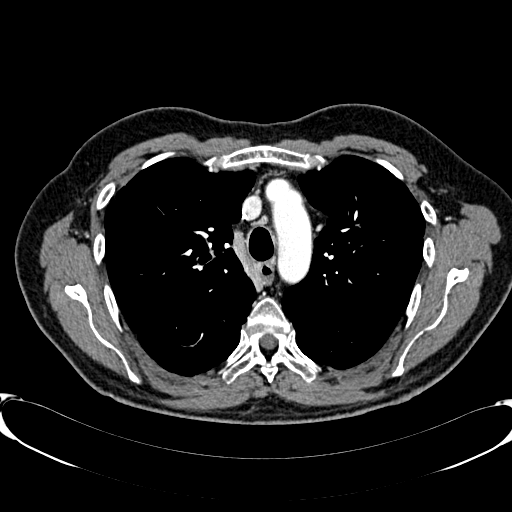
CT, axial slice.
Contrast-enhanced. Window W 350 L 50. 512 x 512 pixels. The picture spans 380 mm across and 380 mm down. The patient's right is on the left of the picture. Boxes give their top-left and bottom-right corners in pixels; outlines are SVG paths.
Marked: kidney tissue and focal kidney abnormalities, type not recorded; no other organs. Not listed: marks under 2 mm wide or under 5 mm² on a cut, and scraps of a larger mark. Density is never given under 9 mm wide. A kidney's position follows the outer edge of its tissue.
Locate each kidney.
No kidney is on this slice, which lies roughly 23 cm above the level of the kidneys.
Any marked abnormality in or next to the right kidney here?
No.
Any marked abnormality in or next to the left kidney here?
No.